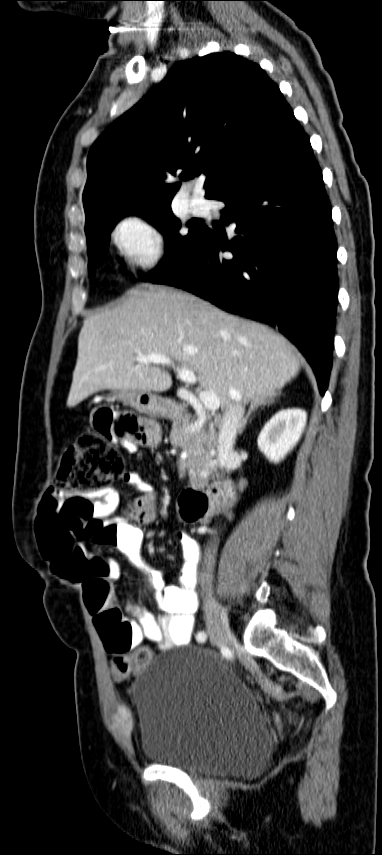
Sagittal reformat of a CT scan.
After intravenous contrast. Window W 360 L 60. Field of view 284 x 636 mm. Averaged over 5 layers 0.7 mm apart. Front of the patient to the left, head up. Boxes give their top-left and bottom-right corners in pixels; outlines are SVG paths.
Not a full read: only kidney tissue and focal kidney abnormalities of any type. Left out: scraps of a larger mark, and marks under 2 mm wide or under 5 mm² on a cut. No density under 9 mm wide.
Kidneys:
The right renal parenchyma is at x1=256 y1=406 x2=308 y2=464.
The right kidney shows no marked focal lesion here.